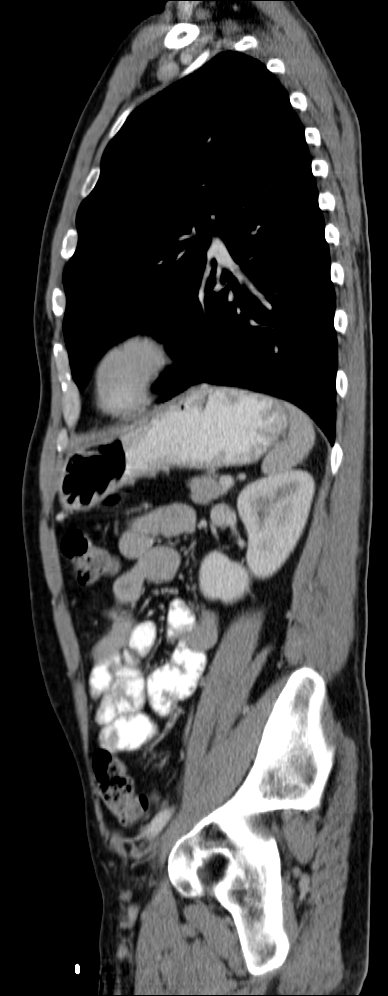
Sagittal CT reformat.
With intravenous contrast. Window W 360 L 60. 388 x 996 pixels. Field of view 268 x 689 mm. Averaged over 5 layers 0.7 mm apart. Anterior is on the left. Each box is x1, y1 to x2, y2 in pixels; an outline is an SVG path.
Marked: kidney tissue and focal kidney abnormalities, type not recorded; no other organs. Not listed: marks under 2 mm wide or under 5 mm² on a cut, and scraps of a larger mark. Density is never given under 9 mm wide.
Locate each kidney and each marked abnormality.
Left kidney tissue: in two parts, outline M210 552H218L227 556L233 563L244 567L249 572V581L243 590V593L236 599L231 601H224L218 597H207L203 594V585L201 583L199 572L206 556Z and outline M292 470L306 471L312 477L314 486L311 494L308 518L305 522L303 533L300 540L292 554L285 560L274 575L261 579L255 575H252L249 571V565L246 553L248 546V533L238 509L237 498L243 490L251 483L265 477L286 473Z.
No focal abnormality is recorded in the left kidney on this cut.